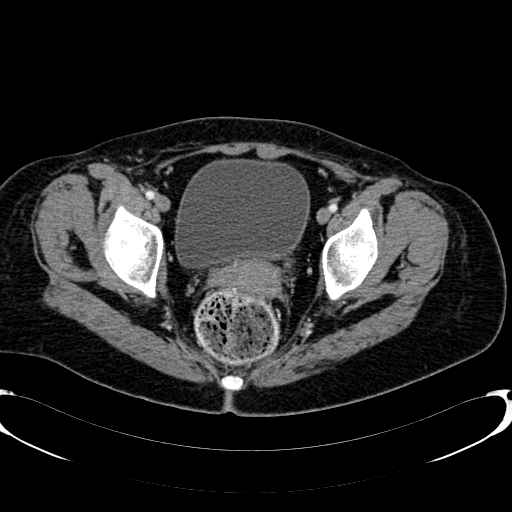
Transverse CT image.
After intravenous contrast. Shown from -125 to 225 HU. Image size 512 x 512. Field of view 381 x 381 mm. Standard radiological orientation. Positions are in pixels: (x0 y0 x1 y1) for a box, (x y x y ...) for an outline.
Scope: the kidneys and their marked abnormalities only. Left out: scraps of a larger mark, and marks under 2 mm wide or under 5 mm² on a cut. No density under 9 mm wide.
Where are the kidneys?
No kidney is on this slice, which lies about 14 cm below the level of the kidneys.
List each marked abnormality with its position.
None.